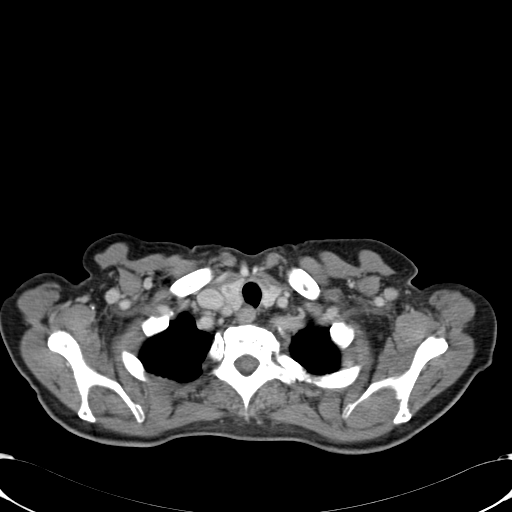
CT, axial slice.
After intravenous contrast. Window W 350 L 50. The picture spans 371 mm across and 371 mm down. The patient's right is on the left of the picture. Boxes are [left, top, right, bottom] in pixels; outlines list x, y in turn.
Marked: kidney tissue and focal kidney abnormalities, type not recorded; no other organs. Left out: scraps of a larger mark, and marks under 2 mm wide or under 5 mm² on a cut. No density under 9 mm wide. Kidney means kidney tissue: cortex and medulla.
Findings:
This slice is roughly 28 cm above the level of the kidneys and shows no kidney.